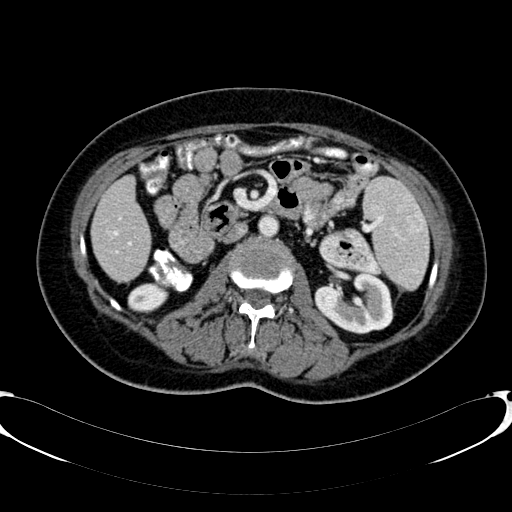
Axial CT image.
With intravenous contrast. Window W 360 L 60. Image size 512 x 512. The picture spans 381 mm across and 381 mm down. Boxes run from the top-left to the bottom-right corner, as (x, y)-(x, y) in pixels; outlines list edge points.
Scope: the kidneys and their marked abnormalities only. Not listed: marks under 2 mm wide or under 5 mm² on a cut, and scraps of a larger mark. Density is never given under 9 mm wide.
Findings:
Right kidney tissue: (126, 281)-(170, 315), at the level of its lower pole. Left kidney tissue: (313, 272)-(395, 335), cut through its interpolar region.
No focal abnormality is marked in either kidney on this image.